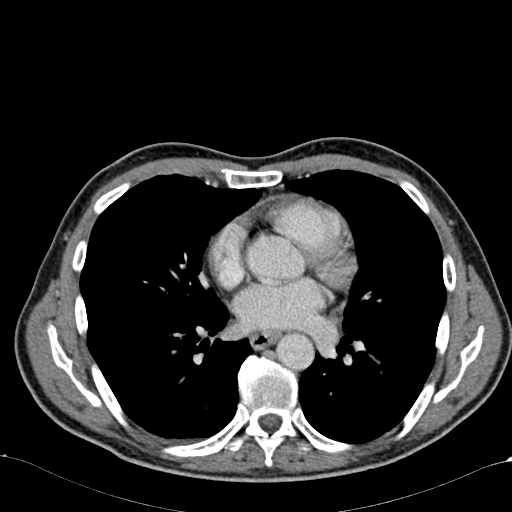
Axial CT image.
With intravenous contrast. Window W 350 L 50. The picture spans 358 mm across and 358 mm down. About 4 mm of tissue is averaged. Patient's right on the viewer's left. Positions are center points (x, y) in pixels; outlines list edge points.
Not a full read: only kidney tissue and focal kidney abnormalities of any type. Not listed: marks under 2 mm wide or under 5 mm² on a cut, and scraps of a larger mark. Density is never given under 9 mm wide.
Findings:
No kidney is on this slice, which lies about 12 cm above the level of the kidney.